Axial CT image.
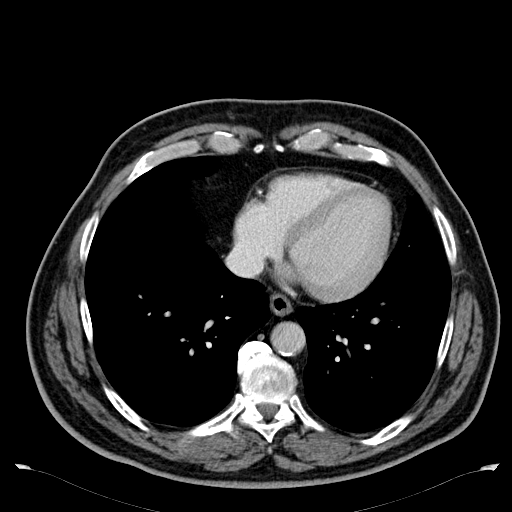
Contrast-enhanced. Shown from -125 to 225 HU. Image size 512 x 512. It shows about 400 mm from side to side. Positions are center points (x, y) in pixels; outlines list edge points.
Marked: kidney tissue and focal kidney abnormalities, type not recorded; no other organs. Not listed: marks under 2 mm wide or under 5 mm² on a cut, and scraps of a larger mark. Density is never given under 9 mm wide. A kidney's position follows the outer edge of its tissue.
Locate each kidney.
This slice is roughly 8 cm above the level of the kidneys and shows no kidney.
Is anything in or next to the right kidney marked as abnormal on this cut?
No.
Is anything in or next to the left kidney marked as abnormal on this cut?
No.